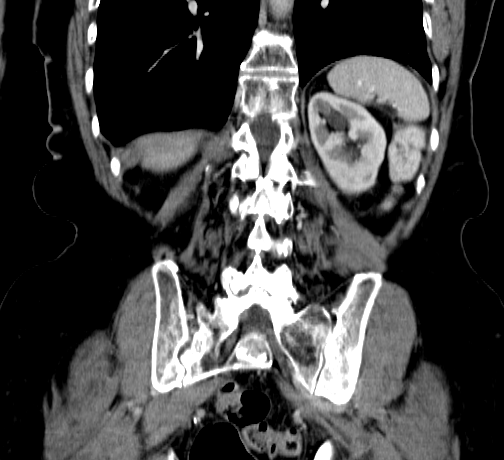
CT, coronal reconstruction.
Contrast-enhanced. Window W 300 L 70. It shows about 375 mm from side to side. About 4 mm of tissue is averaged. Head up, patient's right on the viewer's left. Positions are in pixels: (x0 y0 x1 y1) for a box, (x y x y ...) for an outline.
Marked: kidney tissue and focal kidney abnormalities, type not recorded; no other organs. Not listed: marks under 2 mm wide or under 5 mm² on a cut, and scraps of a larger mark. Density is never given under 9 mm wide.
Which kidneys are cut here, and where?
The right kidney is not seen on this cut. Left kidney tissue: (306 89 388 193).
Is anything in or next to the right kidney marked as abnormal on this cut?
No.
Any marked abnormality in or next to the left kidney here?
No. The left kidney shows no marked abnormality here.